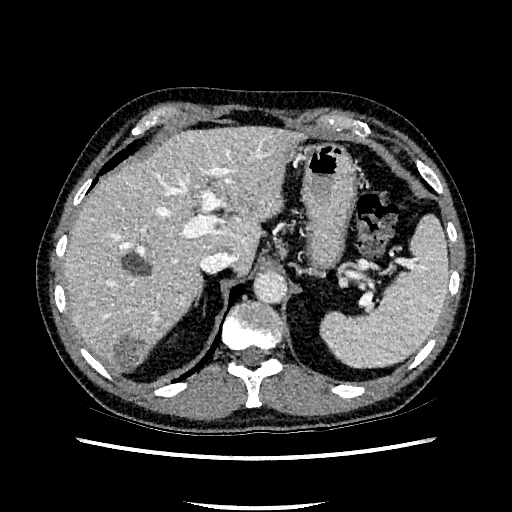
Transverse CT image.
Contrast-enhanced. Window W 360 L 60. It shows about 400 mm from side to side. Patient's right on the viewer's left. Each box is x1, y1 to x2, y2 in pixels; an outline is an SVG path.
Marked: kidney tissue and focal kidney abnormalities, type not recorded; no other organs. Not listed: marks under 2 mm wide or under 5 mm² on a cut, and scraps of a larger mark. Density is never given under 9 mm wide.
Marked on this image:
This slice is less than 3 cm above the level of the kidneys and shows no kidney.